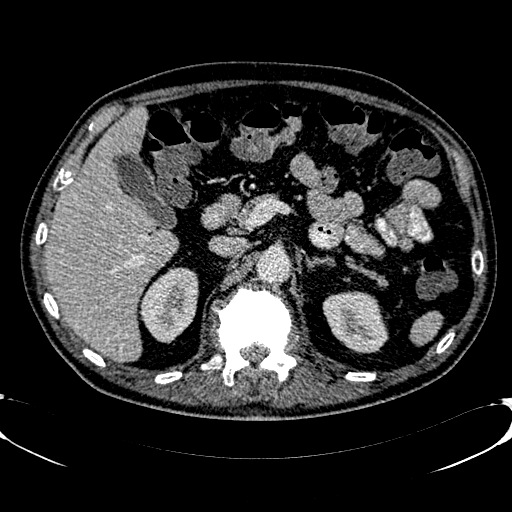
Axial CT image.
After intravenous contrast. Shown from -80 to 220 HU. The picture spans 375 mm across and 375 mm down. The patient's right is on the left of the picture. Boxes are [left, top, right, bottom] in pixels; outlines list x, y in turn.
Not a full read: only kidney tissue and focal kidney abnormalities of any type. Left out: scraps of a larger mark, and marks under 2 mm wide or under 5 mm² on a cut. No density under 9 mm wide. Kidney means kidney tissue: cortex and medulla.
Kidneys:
Right kidney tissue: [139, 266, 200, 344]; the slice crosses its upper pole. Left kidney tissue: [321, 290, 388, 355]; the slice crosses its upper pole.
No focal abnormality is marked in either kidney on this image.